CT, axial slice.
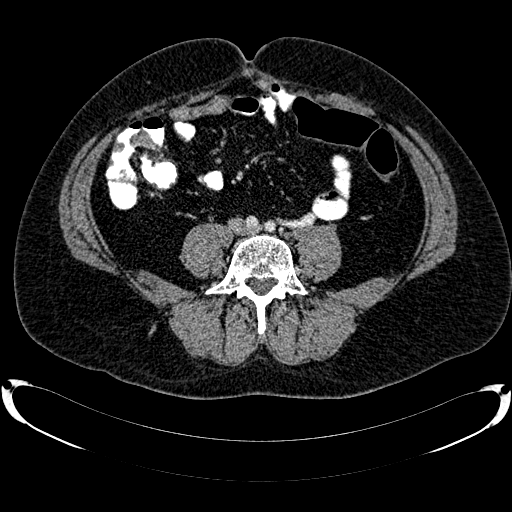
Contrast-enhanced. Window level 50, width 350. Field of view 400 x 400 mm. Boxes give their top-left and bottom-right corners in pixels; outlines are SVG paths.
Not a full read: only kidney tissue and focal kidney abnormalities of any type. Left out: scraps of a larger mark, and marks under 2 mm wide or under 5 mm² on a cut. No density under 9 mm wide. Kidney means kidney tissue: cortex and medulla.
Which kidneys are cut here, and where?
No kidney is on this slice, which lies about 3 cm below the level of the kidneys.
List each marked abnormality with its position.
None.